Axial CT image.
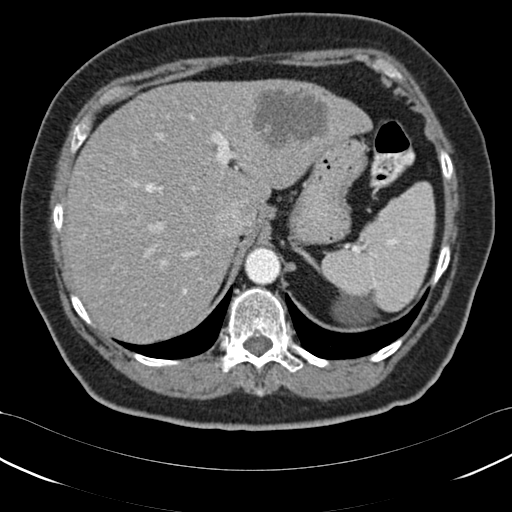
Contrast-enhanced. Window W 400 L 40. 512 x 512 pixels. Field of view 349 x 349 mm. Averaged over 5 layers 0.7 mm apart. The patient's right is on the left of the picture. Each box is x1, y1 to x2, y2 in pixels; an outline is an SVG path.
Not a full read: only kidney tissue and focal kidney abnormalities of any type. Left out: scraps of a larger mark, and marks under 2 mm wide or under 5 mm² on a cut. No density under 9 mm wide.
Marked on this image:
No right kidney on this image. No left kidney tissue is outlined on this cut, only the focal abnormality.
Focal abnormality of the left kidney, 30 x 22 mm, at x1=330 y1=292 x2=376 y2=327; attenuation near 5 HU, near water density.